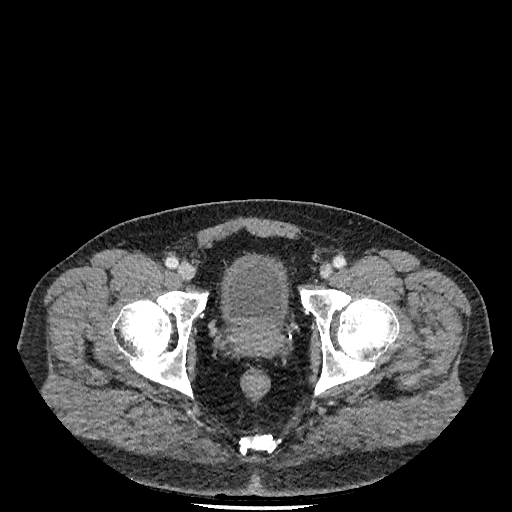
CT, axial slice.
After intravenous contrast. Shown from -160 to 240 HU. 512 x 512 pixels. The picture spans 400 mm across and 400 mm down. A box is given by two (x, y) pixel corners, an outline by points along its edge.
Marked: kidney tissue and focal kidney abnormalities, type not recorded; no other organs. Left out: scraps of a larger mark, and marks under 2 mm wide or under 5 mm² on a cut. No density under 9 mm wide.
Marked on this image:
No kidney is on this slice, which lies about 15 cm below the level of the kidney.